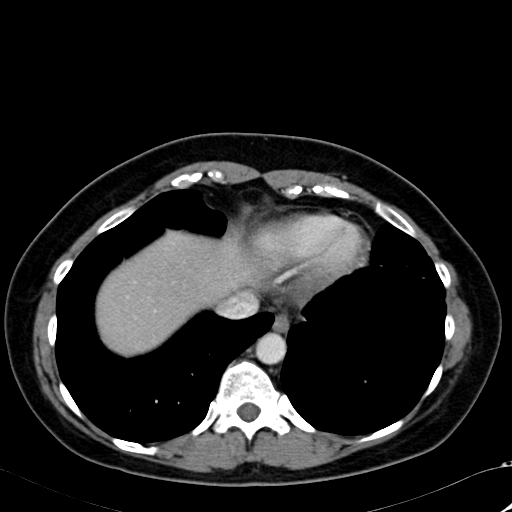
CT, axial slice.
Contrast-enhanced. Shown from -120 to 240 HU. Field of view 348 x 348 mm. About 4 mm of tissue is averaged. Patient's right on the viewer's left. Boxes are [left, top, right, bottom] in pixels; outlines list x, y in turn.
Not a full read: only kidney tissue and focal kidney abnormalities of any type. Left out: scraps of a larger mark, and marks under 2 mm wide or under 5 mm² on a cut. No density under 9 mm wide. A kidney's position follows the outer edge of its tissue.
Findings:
The slice lies above the level of the kidneys, by roughly 3 cm; no kidney tissue is cut.